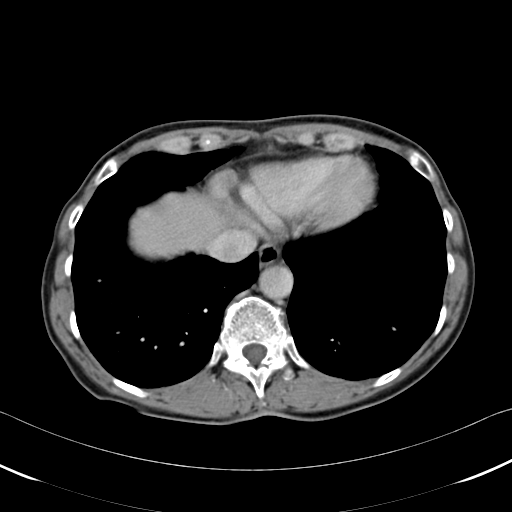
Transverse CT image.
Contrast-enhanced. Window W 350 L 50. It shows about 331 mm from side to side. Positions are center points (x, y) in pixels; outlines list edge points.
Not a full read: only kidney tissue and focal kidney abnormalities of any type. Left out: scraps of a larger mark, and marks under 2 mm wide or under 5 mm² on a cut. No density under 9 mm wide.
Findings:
The slice lies above the level of the kidneys, by about 5 cm; no kidney tissue is cut.